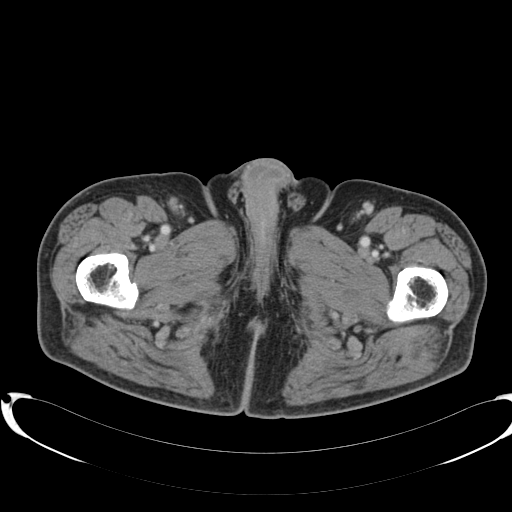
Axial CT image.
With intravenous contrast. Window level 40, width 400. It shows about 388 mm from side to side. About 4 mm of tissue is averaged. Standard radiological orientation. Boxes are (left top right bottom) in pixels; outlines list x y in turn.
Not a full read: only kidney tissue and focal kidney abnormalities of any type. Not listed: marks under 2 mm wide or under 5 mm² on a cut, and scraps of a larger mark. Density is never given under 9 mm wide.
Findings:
The slice lies below the level of the kidneys, by about 23 cm; no kidney tissue is cut.